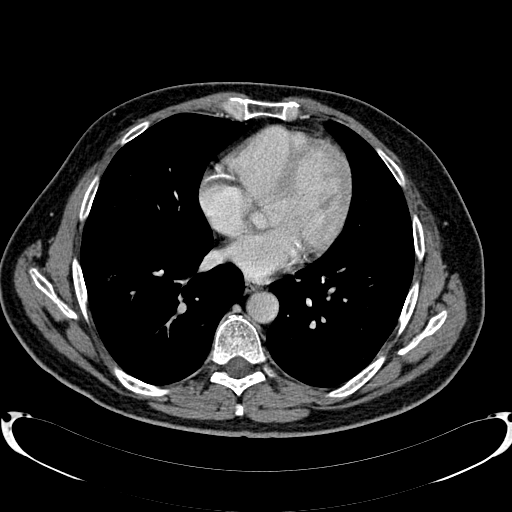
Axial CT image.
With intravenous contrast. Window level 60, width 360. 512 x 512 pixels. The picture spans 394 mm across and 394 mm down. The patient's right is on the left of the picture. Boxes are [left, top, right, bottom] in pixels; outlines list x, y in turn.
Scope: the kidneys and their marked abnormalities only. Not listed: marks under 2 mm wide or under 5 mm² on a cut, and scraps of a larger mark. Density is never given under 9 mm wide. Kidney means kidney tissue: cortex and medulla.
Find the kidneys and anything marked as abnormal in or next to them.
The slice lies above the level of the kidneys, by about 10 cm; no kidney tissue is cut.